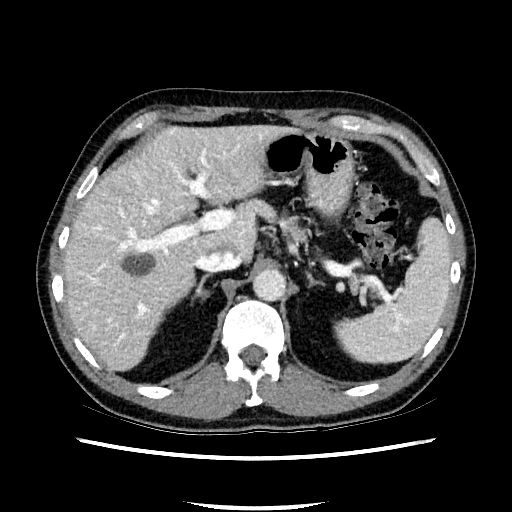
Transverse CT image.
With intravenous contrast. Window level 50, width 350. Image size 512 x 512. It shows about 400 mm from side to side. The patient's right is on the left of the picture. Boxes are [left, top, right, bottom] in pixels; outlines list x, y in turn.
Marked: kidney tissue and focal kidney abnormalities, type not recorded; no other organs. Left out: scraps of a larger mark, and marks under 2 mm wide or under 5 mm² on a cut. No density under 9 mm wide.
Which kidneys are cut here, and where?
This slice is less than 3 cm above the level of the kidneys and shows no kidney.
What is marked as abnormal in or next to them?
None.